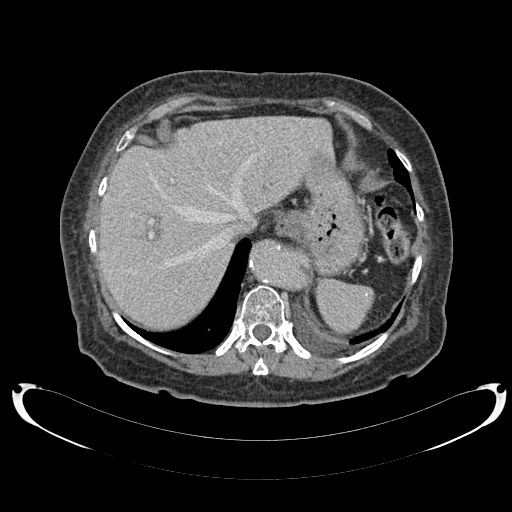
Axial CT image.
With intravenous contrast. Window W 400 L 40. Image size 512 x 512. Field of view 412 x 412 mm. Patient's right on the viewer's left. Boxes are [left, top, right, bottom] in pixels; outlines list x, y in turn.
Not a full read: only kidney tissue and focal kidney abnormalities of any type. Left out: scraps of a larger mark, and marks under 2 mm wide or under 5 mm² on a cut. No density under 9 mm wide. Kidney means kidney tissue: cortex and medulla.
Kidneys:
No kidney is on this slice, which lies about 3 cm above the level of the kidneys.